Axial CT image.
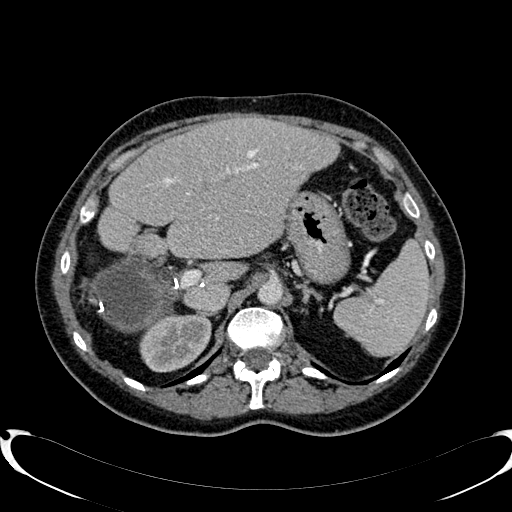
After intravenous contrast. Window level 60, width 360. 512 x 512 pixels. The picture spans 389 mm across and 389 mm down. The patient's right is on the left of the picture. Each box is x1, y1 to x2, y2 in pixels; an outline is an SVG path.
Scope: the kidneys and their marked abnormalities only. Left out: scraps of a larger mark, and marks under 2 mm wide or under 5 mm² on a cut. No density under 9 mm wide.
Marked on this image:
Right kidney tissue: outline M169 316H203L210 322L211 336L210 340L208 341L201 353L187 365L171 372L159 373L148 366L142 355L140 344L144 335L153 323Z; the slice crosses its upper third. The left kidney is not seen on this cut.
The right kidney shows no marked lesion here.